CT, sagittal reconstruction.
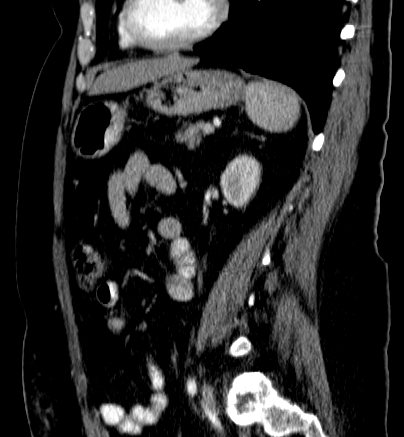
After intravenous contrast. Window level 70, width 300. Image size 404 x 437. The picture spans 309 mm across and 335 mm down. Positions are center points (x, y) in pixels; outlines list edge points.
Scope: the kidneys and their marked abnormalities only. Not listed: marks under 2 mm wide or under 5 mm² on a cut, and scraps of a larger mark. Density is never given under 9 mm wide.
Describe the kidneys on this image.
Left kidney tissue: outline (242, 154) (253, 157) (259, 161) (261, 168) (259, 170) (260, 182) (252, 195) (250, 201) (244, 208) (239, 210) (228, 202) (225, 198) (220, 188) (220, 177) (225, 168) (236, 157).
No lesion is recorded in the left kidney on this cut.